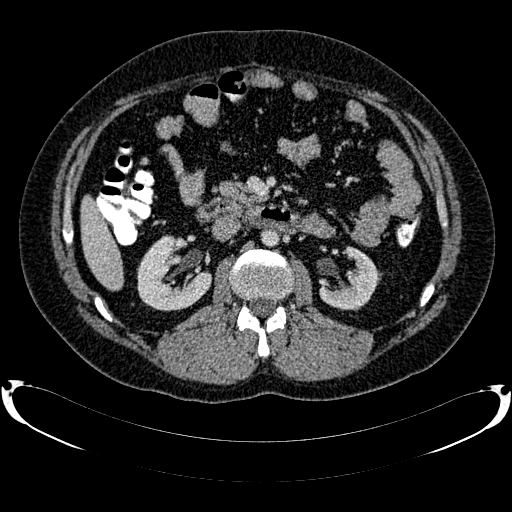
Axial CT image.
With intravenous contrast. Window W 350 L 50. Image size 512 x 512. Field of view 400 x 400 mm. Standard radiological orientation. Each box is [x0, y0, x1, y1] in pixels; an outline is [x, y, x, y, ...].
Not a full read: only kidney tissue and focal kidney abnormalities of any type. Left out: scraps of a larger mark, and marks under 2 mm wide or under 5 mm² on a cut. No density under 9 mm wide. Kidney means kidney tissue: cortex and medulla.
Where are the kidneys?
The right renal parenchyma is at [136, 235, 213, 312]; the slice crosses its mid portion. The left renal parenchyma is at [317, 244, 380, 311]; the slice crosses its mid portion.
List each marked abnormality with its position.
No focal abnormality is marked in either kidney on this image.